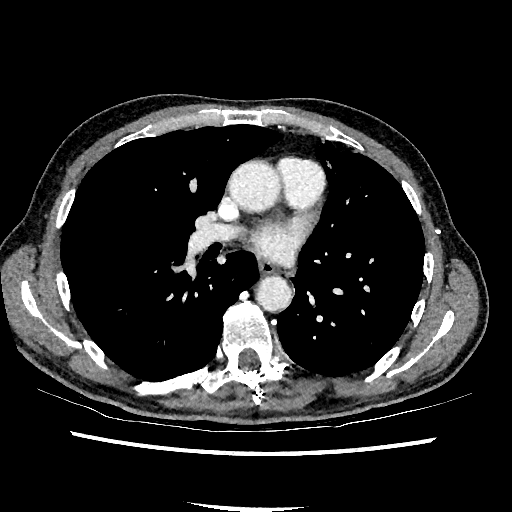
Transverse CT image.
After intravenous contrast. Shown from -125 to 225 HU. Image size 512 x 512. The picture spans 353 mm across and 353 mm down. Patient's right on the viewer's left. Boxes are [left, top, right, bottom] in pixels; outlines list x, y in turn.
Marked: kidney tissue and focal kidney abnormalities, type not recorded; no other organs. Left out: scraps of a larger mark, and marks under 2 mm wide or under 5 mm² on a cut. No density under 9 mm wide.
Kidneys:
No kidney is on this slice, which lies about 12 cm above the level of the kidneys.